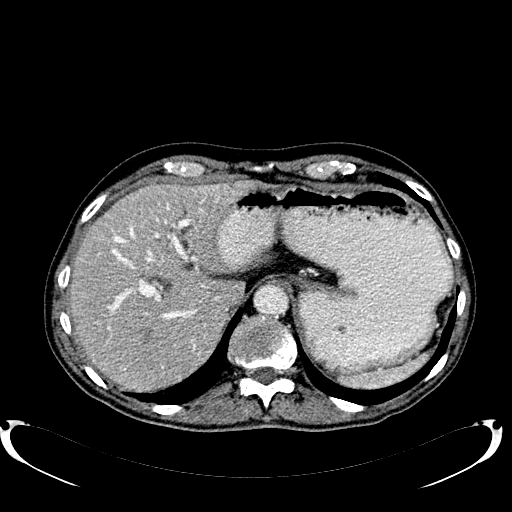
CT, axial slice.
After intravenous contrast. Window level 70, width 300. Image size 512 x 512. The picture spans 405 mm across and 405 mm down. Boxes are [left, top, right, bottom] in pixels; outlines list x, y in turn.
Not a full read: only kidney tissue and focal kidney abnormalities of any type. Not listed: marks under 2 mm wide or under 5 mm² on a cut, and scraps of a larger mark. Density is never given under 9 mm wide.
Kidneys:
This slice is roughly 4 cm above the level of the kidney and shows no kidney.